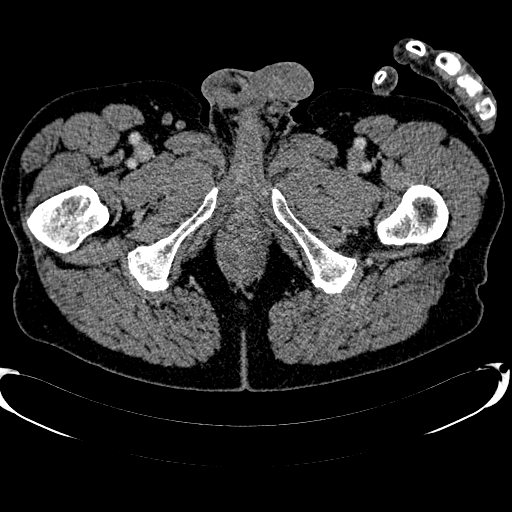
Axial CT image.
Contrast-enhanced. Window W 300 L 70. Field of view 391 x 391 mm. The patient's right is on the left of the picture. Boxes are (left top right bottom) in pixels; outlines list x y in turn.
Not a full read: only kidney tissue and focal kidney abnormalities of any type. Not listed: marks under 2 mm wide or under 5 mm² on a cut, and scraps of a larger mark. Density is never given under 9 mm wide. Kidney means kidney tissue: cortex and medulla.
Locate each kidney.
No kidney is on this slice, which lies about 23 cm below the level of the kidneys.
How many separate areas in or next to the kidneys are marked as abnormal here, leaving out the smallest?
None.